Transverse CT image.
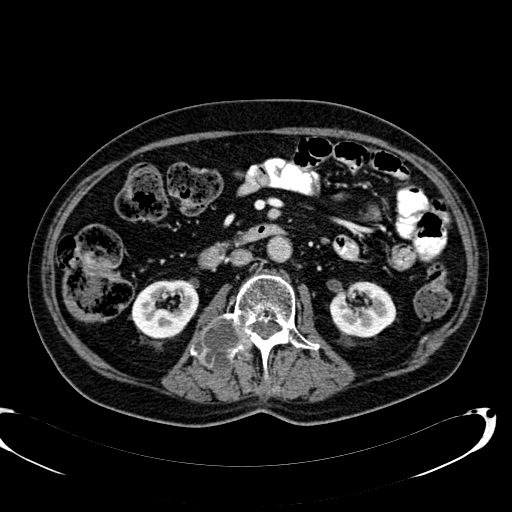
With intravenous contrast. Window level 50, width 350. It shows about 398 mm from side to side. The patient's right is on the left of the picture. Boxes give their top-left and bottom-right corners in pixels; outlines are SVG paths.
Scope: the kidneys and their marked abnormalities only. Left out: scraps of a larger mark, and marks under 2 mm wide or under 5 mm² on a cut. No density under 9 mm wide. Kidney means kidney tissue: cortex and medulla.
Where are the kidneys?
Right kidney x1=131 y1=279 x2=200 y2=341. Left kidney tissue: x1=328 y1=280 x2=398 y2=340.
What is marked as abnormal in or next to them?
- Left renal focal abnormality, at x1=338 y1=333 x2=353 y2=348; only its edge is cut here.
The right kidney shows no marked focal abnormality here.